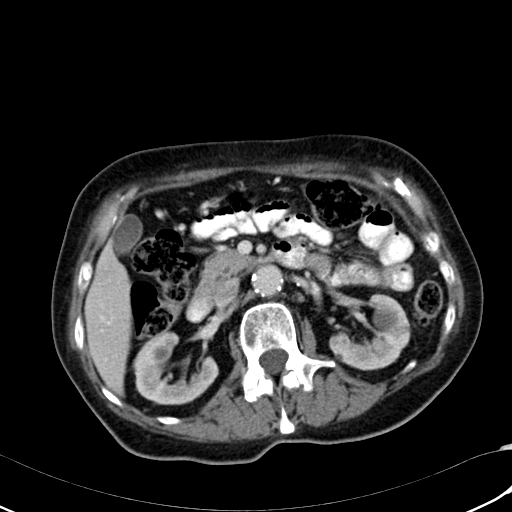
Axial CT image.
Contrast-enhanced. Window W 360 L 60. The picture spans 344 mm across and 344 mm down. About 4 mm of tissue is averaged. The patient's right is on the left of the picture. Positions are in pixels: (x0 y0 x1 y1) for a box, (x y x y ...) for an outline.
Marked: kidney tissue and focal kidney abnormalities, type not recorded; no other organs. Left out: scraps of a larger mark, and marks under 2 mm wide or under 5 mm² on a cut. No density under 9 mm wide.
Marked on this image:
Right kidney (132 332 221 407). Left kidney tissue: outline (374 295 390 296 402 307 405 311 410 324 409 331 411 332 411 338 406 347 403 349 400 356 391 365 386 366 382 369 371 370 353 368 342 362 343 357 340 354 334 354 332 352 329 346 329 340 334 336 345 334 351 341 355 341 360 344 363 340 370 342 373 339 376 328 379 330 388 331 396 322 397 318 393 314 374 313 374 311 369 305 370 299), cut through its mid portion.
| Finding and side | Description | Size on this cut | Attenuation | Position |
|---|---|---|---|---|
| focal lesion, right kidney | seen only at its margin on this cut | - | - | (155 346 169 360) |
| focal lesion, left kidney | medial part | 0.6 x 0.5 cm | - | (334 353 344 363) |
| focal lesion, left kidney | anterior part | 1.7 x 1.3 cm | attenuation near 35 HU, hypodense to the adjacent parenchyma (105 HU) | (371 312 398 332) |